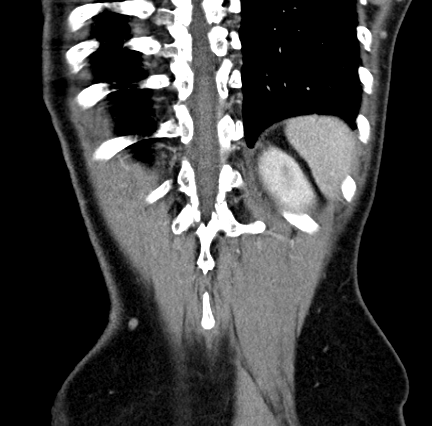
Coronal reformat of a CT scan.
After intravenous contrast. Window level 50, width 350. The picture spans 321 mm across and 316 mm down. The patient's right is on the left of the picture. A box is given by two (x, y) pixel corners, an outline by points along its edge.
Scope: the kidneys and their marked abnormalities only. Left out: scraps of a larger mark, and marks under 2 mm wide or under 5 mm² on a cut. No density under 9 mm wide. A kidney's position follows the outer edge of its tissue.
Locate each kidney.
No right kidney on this image. Left kidney tissue: outline (269, 146) (276, 147) (291, 156) (301, 168) (314, 192) (314, 204) (309, 206) (302, 213) (293, 213) (279, 207) (261, 181) (258, 172) (258, 159) (264, 149) (266, 149).
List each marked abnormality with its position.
No focal abnormality is marked in the left kidney on this image.